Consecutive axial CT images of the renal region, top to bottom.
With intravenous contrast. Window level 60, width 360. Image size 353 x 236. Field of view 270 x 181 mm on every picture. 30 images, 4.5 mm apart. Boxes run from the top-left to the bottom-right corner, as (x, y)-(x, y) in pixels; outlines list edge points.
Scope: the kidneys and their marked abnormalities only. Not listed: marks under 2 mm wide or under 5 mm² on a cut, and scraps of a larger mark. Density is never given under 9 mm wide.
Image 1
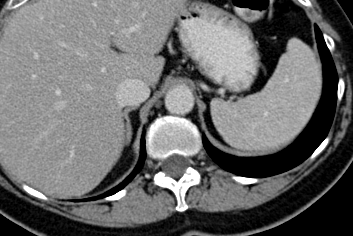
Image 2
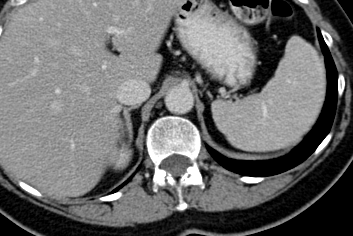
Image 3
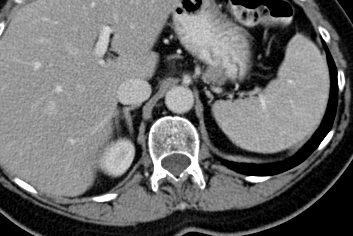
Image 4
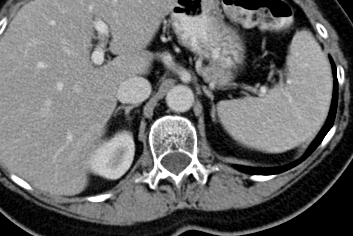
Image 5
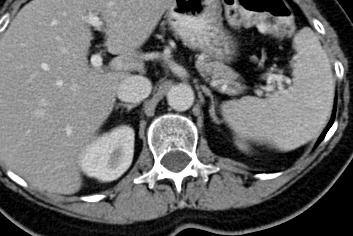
Right kidney: first seen on image 2. Images 1 to 5: no focal lesion recorded.
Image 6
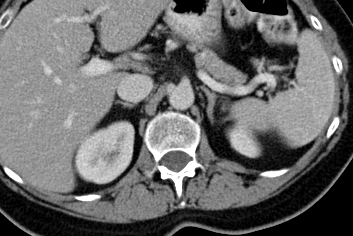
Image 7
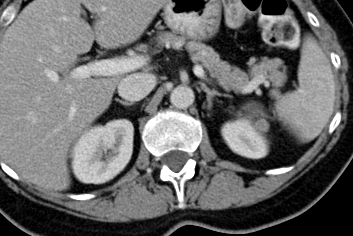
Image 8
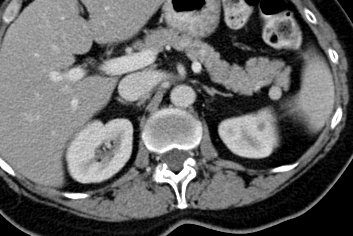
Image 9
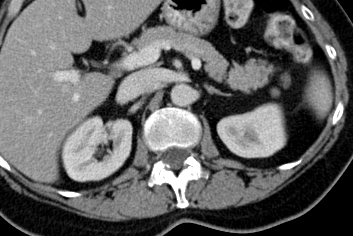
Left kidney: first seen on image 6. Image 6: right kidney (75, 119)-(137, 186) and left kidney (227, 126)-(261, 159). Images 6 to 9: no focal lesion recorded.
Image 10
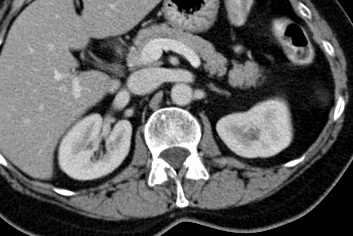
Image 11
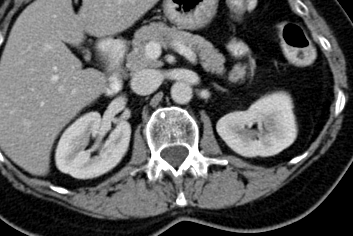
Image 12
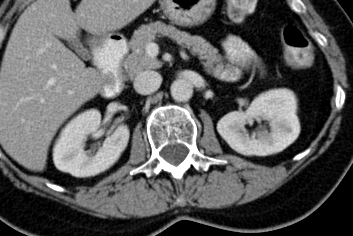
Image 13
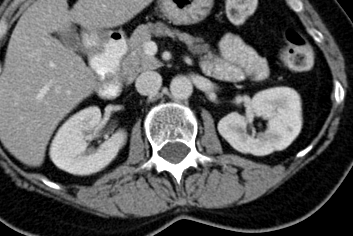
On image 10, right kidney (58, 112)-(134, 182) and left kidney (214, 98)-(293, 160). Images 10 to 13: no focal lesion recorded.
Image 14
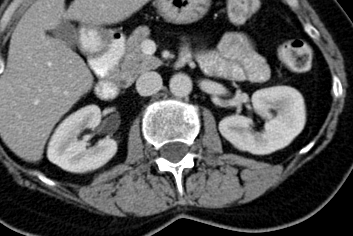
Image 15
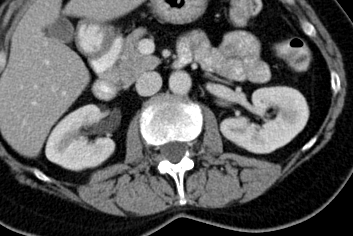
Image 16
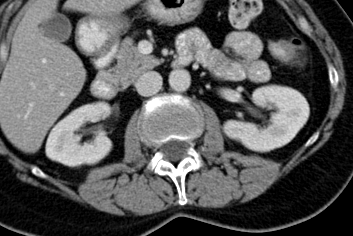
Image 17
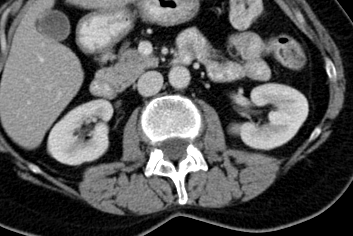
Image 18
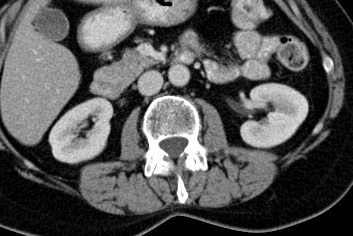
On image 15, right kidney (43, 103)-(116, 171) and left kidney (218, 85)-(311, 155). No focal lesion is marked on images 14 to 18.
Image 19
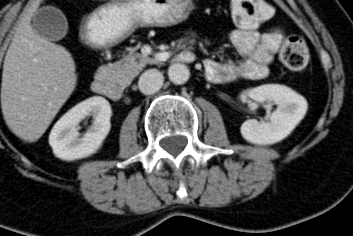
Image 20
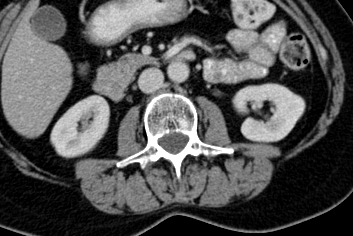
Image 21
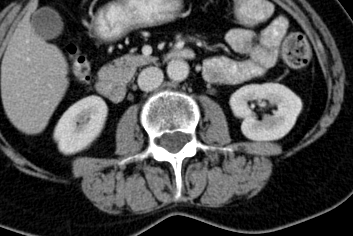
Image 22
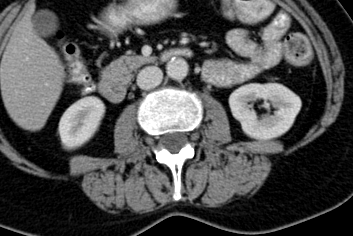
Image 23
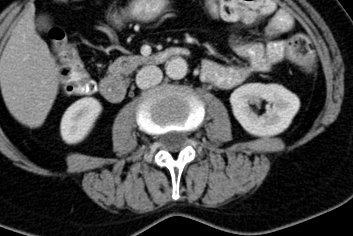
On image 23, right kidney (59, 95)-(103, 145) and left kidney (229, 81)-(302, 140). No focal lesion is marked on images 19 to 23.
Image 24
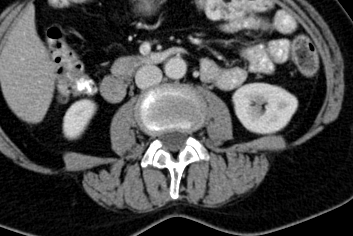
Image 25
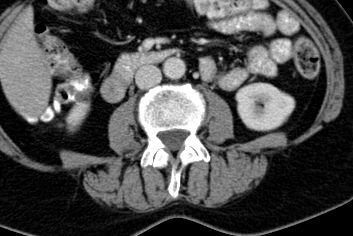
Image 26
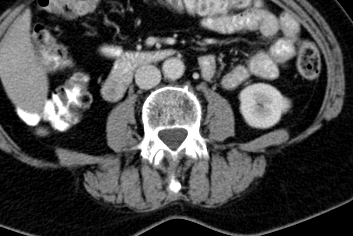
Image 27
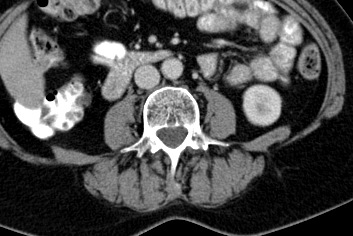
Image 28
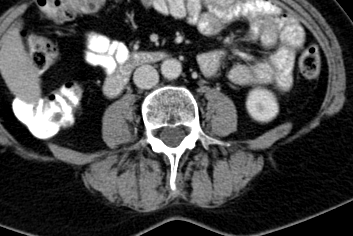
On image 24, right kidney (61, 98)-(97, 140) and left kidney (231, 81)-(299, 136). Images 24 to 28: no focal lesion recorded. Right kidney: last seen on image 25.
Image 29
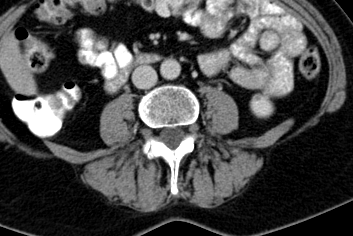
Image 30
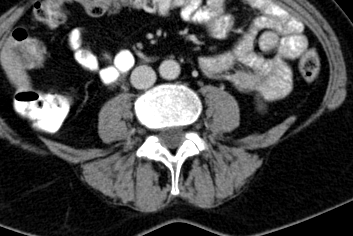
On image 29, left kidney (248, 93)-(276, 120). Images 29 to 30: no focal lesion recorded. Left kidney: last seen on image 29.
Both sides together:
Right kidney: about 12 cm long, about 140 mL of kidney tissue, no marked focal lesions.
Left kidney: about 12 cm long, about 150 mL of kidney tissue, no marked focal lesions.